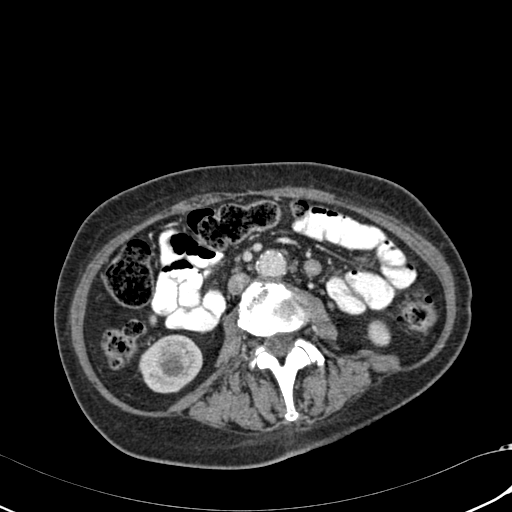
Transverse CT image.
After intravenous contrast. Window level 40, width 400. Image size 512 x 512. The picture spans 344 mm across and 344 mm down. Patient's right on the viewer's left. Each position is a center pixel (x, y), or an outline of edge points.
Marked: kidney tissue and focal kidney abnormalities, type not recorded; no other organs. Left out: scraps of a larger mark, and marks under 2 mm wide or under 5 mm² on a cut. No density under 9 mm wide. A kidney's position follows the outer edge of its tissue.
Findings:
Right kidney tissue: outline (167, 336) (184, 336) (190, 339) (199, 348) (202, 354) (202, 366) (195, 378) (191, 383) (173, 393) (162, 393) (153, 390) (144, 380) (141, 368) (142, 357) (145, 352) (159, 339), at the level of its lower third. Left kidney tissue: outline (372, 320) (384, 321) (385, 325) (390, 330) (390, 342) (387, 345) (385, 345) (384, 347) (381, 347) (380, 345) (374, 344) (371, 341) (371, 339) (369, 338) (368, 327) (369, 323), cut through its lower third.
14 x 12 mm focal abnormality of the right kidney, at center (172, 368); attenuation near 20 HU, hypodense to the adjacent parenchyma (110 HU).